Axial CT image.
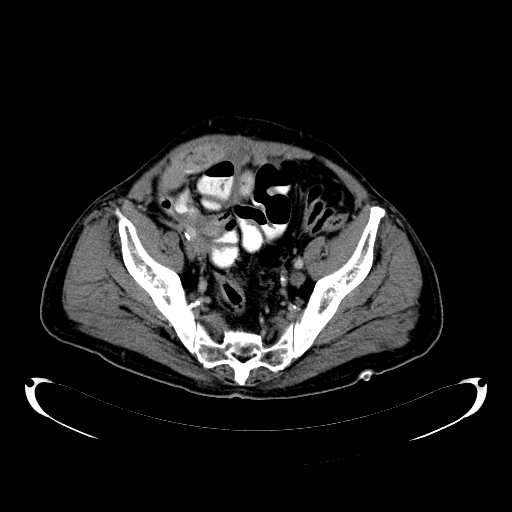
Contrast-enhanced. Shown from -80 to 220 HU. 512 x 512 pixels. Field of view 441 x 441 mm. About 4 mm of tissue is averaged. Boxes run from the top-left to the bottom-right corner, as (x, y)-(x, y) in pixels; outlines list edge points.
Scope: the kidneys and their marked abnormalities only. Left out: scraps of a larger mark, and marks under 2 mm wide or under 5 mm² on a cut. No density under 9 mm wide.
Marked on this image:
No kidney is on this slice, which lies about 6 cm below the level of the kidneys.